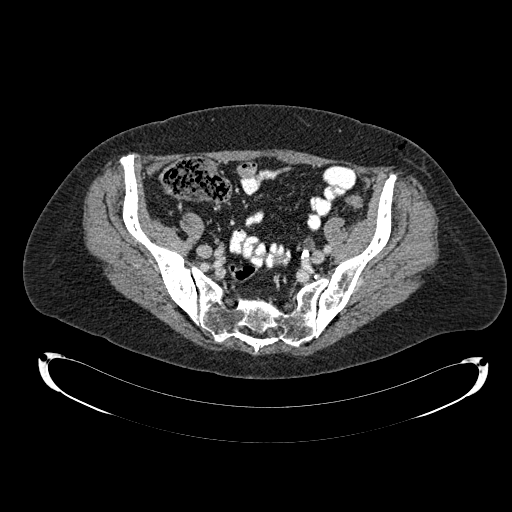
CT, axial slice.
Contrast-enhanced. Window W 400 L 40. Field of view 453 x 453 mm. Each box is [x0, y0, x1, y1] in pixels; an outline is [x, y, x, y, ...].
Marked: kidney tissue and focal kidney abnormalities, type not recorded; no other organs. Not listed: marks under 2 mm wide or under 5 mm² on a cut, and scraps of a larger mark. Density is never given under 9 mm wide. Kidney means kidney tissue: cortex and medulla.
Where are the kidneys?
The slice lies below the level of the kidneys, by about 8 cm; no kidney tissue is cut.
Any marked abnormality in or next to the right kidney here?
No.
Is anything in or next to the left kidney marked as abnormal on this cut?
No.